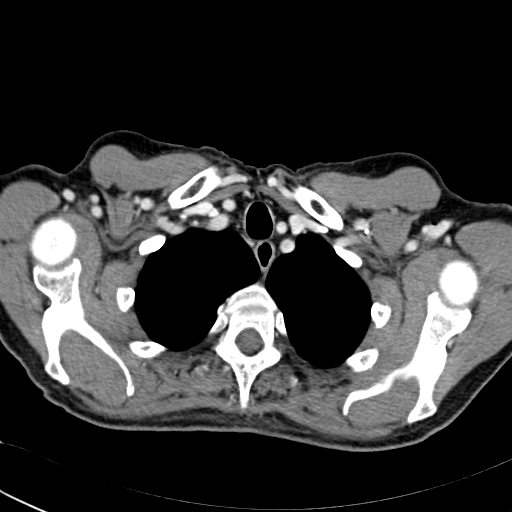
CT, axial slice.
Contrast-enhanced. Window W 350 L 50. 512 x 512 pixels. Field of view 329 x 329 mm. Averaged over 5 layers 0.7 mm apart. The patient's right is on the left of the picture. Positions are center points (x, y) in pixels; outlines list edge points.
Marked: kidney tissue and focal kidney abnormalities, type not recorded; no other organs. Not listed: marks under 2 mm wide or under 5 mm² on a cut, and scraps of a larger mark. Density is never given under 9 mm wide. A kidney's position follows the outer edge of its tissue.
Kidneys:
The slice lies above the level of the kidney, by roughly 25 cm; no kidney tissue is cut.